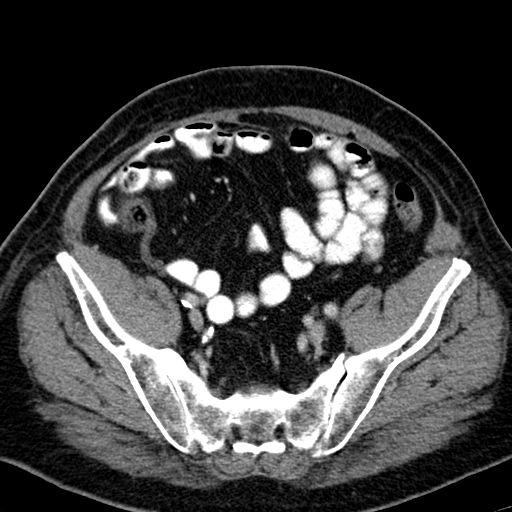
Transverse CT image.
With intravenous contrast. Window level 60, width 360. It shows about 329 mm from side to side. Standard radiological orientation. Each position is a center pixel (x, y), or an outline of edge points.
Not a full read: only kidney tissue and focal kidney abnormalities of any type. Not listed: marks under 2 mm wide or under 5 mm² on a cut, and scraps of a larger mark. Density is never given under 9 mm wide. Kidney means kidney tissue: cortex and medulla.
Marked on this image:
This slice is about 9 cm below the level of the kidneys and shows no kidney.